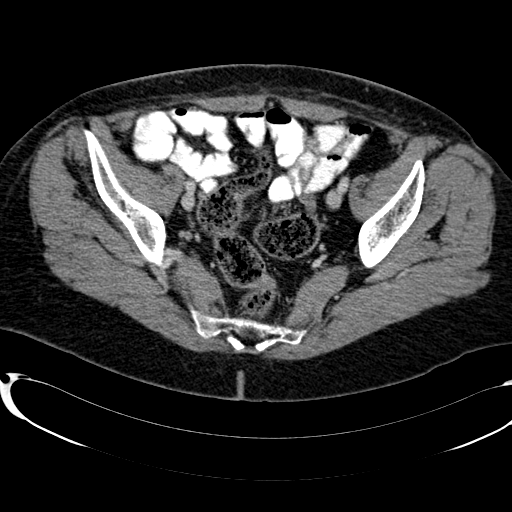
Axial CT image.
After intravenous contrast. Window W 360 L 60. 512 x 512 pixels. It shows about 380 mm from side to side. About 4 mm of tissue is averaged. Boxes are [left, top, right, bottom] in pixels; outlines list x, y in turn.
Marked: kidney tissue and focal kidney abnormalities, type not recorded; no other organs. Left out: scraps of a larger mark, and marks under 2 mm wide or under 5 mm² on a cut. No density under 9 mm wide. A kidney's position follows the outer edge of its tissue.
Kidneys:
The slice lies below the level of the kidneys, by about 8 cm; no kidney tissue is cut.